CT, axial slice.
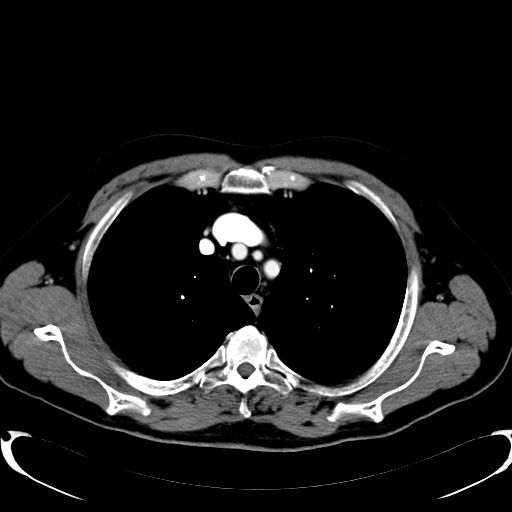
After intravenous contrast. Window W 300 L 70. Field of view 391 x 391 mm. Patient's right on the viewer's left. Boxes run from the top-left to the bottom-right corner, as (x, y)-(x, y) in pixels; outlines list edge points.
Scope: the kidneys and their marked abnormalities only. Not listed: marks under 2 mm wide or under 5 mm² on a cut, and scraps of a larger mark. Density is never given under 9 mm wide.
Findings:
No kidney is on this slice, which lies roughly 25 cm above the level of the kidney.